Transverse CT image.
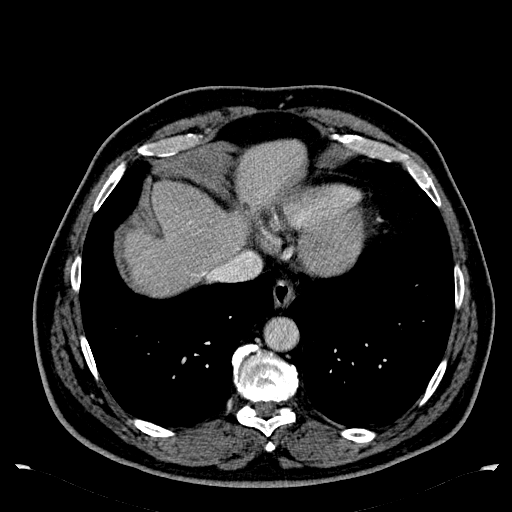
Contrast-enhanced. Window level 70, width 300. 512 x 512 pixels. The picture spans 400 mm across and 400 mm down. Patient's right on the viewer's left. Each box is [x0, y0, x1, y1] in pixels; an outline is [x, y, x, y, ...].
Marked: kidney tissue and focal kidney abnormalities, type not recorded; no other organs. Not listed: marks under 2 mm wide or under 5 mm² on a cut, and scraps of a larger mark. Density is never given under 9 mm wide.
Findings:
No kidney is on this slice, which lies about 5 cm above the level of the kidneys.